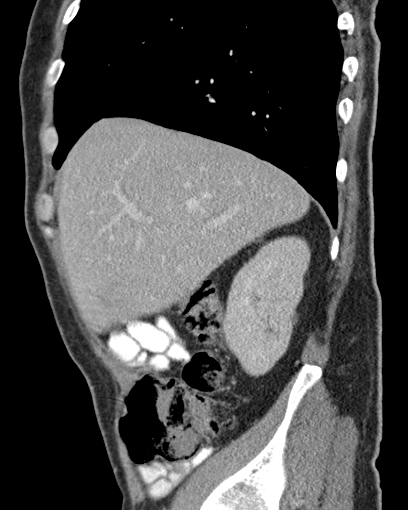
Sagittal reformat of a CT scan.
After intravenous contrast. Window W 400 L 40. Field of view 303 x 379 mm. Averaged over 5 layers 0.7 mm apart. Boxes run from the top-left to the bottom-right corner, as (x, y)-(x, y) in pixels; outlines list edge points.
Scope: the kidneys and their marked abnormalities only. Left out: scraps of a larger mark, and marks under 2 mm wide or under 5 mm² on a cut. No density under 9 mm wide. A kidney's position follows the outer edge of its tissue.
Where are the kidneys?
Right kidney tissue: outline (281, 238) (301, 238) (308, 249) (308, 265) (303, 273) (302, 292) (291, 320) (291, 333) (286, 347) (280, 358) (269, 371) (260, 375) (255, 375) (251, 374) (244, 368) (242, 363) (231, 348) (226, 337) (224, 320) (227, 302) (232, 286) (239, 272) (253, 259) (260, 250).
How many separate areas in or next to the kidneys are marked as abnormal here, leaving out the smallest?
One.
Right renal focal lesion, at (291, 316)-(298, 323); under 5 mm on this cut.